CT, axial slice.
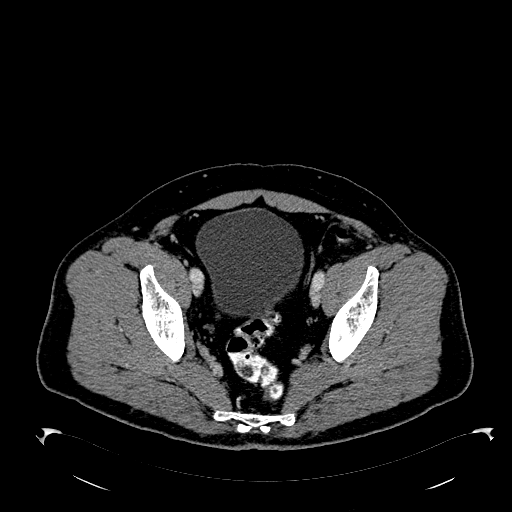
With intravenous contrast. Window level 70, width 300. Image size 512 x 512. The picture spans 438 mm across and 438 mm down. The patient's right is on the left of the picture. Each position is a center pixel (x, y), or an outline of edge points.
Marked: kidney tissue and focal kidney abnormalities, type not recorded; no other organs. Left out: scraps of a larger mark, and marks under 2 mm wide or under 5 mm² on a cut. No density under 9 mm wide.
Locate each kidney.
This slice is about 12 cm below the level of the kidneys and shows no kidney.
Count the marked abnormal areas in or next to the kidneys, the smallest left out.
None.